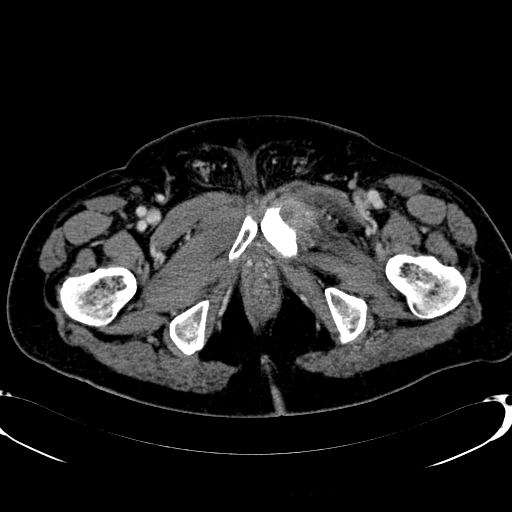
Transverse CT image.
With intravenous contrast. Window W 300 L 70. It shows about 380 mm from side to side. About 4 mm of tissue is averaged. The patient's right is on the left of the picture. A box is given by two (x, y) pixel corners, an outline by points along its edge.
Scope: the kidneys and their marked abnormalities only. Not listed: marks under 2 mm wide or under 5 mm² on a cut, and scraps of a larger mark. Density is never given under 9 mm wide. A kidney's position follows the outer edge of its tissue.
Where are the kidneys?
This slice is roughly 21 cm below the level of the kidneys and shows no kidney.
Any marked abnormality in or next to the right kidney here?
No.
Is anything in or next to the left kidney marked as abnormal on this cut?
No.